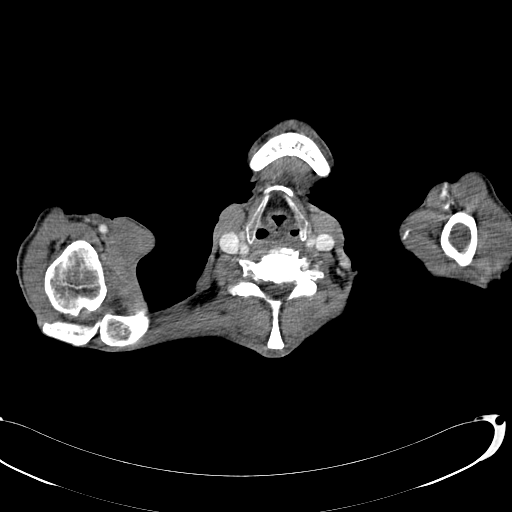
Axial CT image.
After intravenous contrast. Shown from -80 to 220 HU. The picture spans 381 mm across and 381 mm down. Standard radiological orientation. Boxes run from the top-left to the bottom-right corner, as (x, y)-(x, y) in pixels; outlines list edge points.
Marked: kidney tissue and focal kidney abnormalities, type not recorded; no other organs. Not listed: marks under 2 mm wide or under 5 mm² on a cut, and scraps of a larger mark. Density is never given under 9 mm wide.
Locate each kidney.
The slice lies above the level of the kidney, by roughly 36 cm; no kidney tissue is cut.
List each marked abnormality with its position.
None.